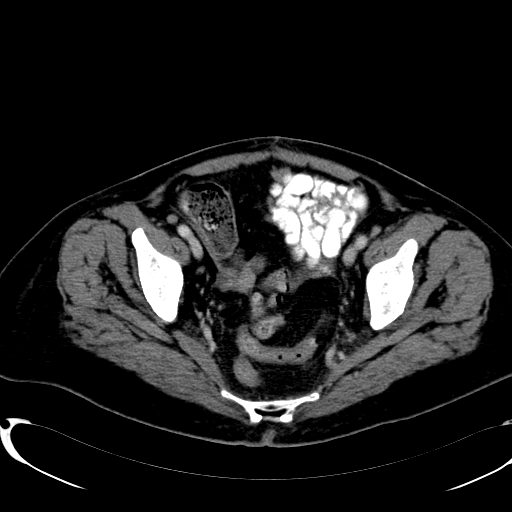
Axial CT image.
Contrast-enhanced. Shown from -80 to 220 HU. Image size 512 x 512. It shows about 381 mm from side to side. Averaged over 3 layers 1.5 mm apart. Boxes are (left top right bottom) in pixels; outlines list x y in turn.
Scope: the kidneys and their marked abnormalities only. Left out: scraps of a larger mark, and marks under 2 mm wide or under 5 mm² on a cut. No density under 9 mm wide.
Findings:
No kidney is on this slice, which lies roughly 12 cm below the level of the kidneys.